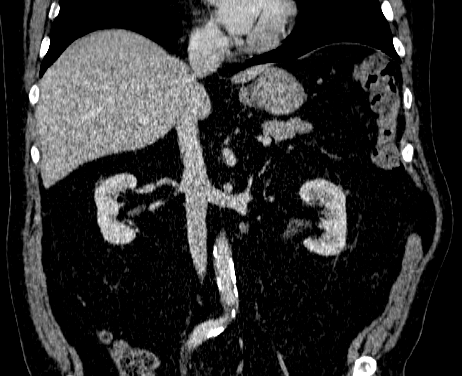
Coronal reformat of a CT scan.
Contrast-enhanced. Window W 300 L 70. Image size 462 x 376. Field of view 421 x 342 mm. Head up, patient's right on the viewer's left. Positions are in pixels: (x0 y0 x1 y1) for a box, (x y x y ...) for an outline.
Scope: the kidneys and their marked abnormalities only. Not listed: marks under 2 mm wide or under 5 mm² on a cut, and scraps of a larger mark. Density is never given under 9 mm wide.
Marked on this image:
Right kidney tissue: outline (120 173 131 173 135 176 137 180 134 188 126 190 121 193 117 199 120 204 118 215 119 221 125 226 128 226 133 229 136 236 132 242 124 244 122 246 116 246 106 241 97 224 97 207 94 201 94 193 103 181). Left kidney tissue: outline (313 180 324 180 332 183 341 188 347 197 345 204 347 240 343 252 341 252 338 255 317 255 311 252 303 245 304 239 313 239 315 241 317 241 325 233 322 226 325 221 326 215 320 202 314 201 312 199 304 201 300 198 301 188 307 181).
No lesion is recorded in either kidney on this cut.